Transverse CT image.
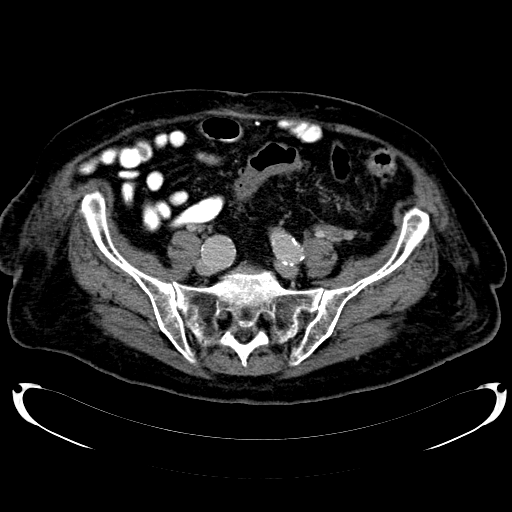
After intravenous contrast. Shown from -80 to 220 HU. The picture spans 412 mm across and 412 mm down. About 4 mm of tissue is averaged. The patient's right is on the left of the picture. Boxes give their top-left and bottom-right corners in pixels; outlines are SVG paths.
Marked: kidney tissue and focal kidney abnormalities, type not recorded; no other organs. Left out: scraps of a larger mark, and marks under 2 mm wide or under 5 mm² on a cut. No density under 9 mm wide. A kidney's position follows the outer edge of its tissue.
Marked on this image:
The slice lies below the level of the kidneys, by about 7 cm; no kidney tissue is cut.